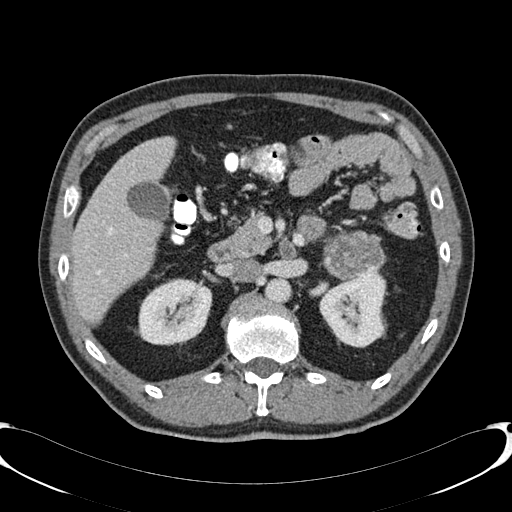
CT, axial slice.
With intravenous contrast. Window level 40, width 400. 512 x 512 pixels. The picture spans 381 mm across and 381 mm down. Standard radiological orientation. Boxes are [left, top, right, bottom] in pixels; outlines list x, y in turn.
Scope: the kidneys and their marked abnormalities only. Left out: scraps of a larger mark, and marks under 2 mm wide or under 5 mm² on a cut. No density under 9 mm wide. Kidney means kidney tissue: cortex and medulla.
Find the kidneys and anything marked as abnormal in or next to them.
The right renal parenchyma is at [139, 278, 214, 347], at the level of its upper pole. Left kidney tissue: outline [378, 268, 381, 268, 379, 273, 379, 277, 384, 284, 383, 302, 382, 306, 380, 307, 380, 315, 382, 316, 383, 323, 382, 336, 363, 348, 357, 348, 353, 347, 352, 345, 345, 344, 337, 339, 332, 329, 329, 327, 327, 321, 321, 314, 321, 301, 323, 300, 325, 294, 329, 290, 343, 284, 344, 282, 347, 282, 348, 279]; the slice crosses its upper pole.
| Finding and side | Description | Size on this cut | Attenuation | Position |
|---|---|---|---|---|
| lesion, left kidney | anterior part | 47 by 36 mm | attenuation near 60 HU, hypodense to the adjacent parenchyma (155 HU) | outline [353, 231, 365, 232, 369, 236, 379, 235, 381, 238, 381, 246, 385, 254, 385, 259, 383, 265, 380, 268, 358, 275, 347, 281, 342, 281, 329, 273, 322, 264, 322, 258, 324, 254, 324, 243, 326, 238, 329, 236, 337, 235, 342, 232, 351, 233] |
The right kidney shows no marked lesion here.